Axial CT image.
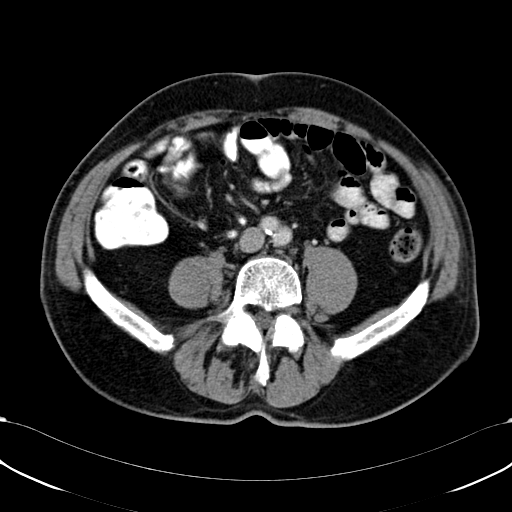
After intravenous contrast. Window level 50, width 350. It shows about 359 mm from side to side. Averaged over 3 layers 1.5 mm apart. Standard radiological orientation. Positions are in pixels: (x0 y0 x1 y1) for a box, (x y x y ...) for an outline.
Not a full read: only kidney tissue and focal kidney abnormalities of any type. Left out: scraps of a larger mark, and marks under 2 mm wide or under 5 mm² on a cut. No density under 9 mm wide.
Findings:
This slice is less than 3 cm below the level of the kidneys and shows no kidney.